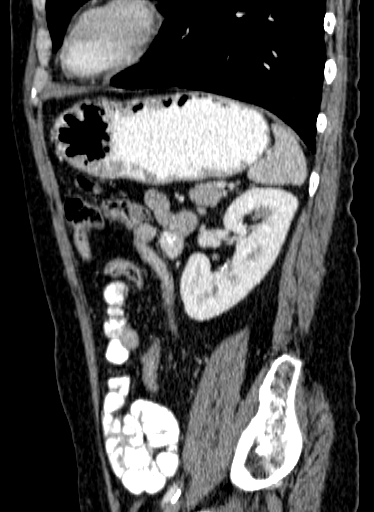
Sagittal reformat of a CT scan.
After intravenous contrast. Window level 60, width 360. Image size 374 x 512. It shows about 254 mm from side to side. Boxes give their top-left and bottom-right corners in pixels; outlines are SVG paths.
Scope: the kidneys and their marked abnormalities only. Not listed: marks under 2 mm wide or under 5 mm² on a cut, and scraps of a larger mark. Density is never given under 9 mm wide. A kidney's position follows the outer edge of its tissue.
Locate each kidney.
Left kidney tissue: x1=178 y1=186 x2=299 y2=324.
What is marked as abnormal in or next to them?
No lesion is recorded in the left kidney on this cut.